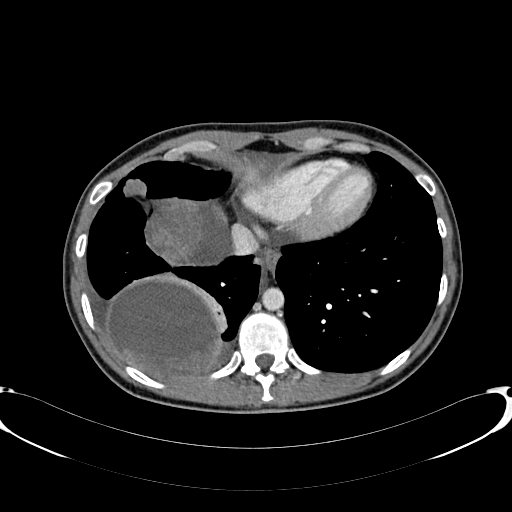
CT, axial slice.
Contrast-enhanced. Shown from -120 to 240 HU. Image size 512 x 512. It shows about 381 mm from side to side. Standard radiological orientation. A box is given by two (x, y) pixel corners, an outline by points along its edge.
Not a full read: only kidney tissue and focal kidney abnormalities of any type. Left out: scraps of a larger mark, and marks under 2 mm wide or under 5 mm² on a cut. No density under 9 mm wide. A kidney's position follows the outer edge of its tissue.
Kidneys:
The slice lies above the level of the kidneys, by roughly 4 cm; no kidney tissue is cut.